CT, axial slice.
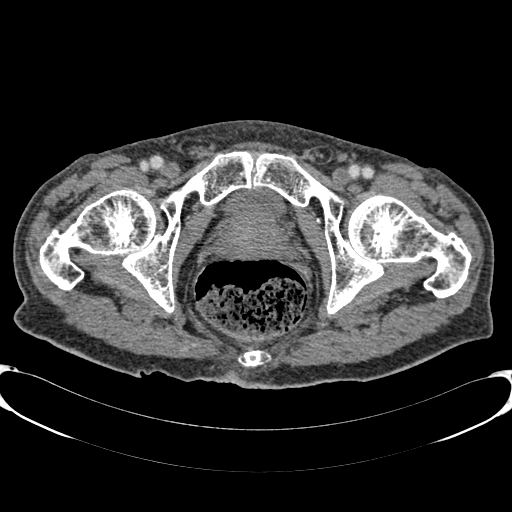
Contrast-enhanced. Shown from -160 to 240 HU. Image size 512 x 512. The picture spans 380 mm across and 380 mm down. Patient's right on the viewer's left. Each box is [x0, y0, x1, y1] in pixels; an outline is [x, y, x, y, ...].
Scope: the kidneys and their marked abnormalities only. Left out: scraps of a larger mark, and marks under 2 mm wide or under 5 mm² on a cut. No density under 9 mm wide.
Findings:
No kidney is on this slice, which lies about 21 cm below the level of the kidneys.